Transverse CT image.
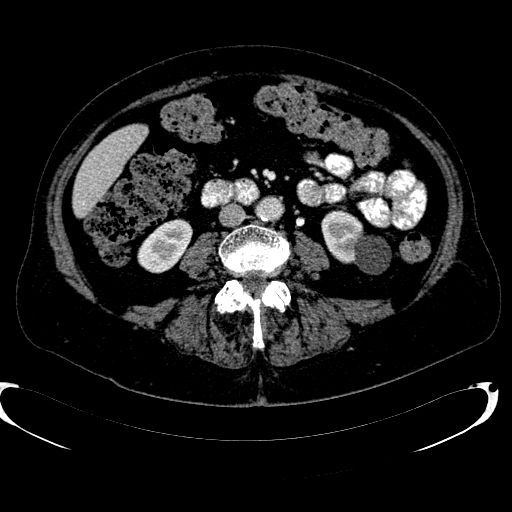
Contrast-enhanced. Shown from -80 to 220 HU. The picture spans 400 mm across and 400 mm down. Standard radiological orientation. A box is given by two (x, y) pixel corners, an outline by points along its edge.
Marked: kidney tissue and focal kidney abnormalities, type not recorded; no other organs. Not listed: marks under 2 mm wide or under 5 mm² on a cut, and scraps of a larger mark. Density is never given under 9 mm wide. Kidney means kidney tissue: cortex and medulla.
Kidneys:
Right kidney tissue: (136, 217)-(194, 275), at the level of its lower third. Left kidney tissue: outline (337, 211) (344, 212) (354, 217) (356, 220) (360, 222) (363, 229) (370, 235) (360, 235) (354, 242) (355, 263) (351, 262) (349, 264) (343, 264) (337, 259) (330, 252) (325, 237) (323, 235) (322, 222) (325, 217) (328, 214), cut through its lower third.
- The left kidney has an abnormality of 34 x 29 mm, posterolateral part, outline (363, 234) (364, 236) (373, 236) (377, 238) (380, 237) (385, 240) (389, 246) (392, 253) (392, 261) (388, 267) (381, 273) (370, 274) (364, 272) (355, 263) (354, 241) (359, 235); average density 10 HU, near water density.
No focal abnormality is marked in the right kidney on this image.